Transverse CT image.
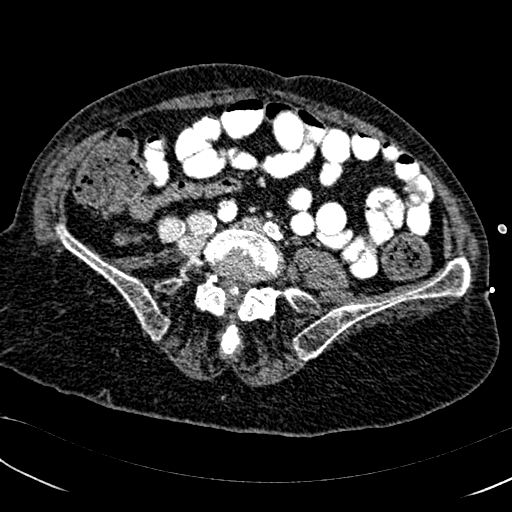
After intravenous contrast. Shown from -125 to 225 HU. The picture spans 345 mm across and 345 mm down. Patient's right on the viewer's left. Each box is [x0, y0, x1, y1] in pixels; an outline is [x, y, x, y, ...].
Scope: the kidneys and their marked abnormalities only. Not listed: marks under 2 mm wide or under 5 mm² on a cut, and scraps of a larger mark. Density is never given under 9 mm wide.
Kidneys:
The slice lies below the level of the kidney, by about 6 cm; no kidney tissue is cut.